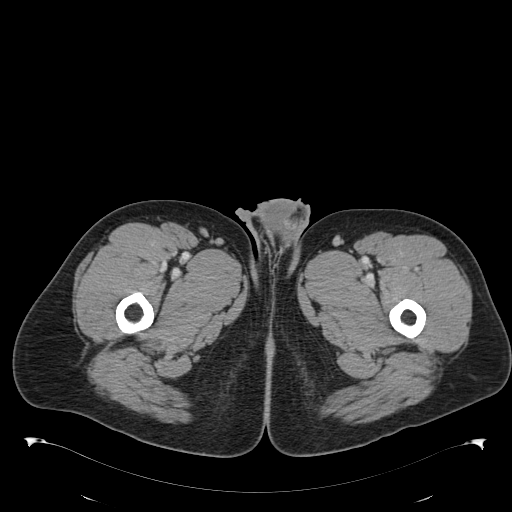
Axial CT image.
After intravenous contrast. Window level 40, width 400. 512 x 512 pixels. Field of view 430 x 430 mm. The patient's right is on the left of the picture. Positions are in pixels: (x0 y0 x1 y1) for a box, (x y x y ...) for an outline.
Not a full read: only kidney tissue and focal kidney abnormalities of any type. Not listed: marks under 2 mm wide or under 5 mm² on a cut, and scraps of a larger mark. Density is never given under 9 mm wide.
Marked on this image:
No kidney is on this slice, which lies about 31 cm below the level of the kidneys.